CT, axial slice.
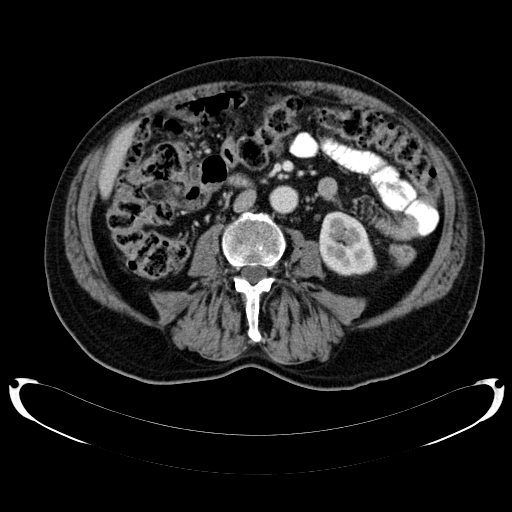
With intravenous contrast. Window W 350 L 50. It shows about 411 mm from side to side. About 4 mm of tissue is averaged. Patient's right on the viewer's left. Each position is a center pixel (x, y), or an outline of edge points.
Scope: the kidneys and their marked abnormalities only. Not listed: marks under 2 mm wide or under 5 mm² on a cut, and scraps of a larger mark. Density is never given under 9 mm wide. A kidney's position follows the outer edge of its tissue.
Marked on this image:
No right kidney on this image. Left kidney tissue: outline (332, 211) (344, 213) (358, 220) (365, 228) (376, 261) (375, 268) (372, 271) (359, 275) (343, 275) (330, 269) (322, 260) (319, 252) (320, 232) (325, 216), cut through its lower pole.
No focal abnormality is marked in the left kidney on this image.